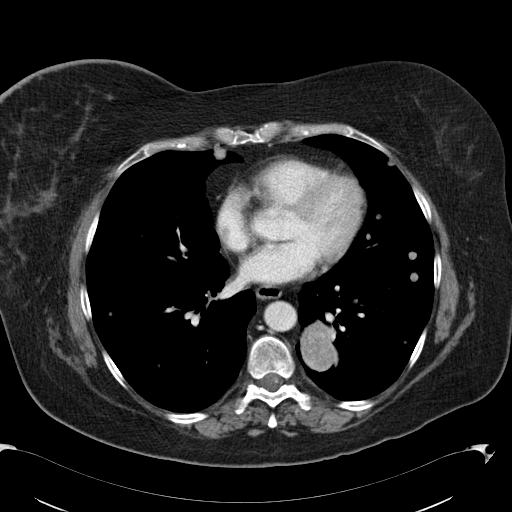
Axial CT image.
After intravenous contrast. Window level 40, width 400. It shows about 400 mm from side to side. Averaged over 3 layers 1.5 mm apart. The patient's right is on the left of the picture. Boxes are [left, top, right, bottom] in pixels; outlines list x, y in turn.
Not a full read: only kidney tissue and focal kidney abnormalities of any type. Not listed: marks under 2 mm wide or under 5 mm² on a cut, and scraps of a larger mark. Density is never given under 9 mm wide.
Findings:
No kidney is on this slice, which lies roughly 8 cm above the level of the kidneys.